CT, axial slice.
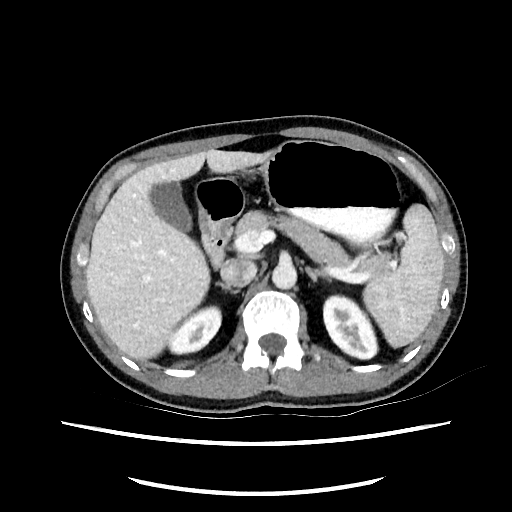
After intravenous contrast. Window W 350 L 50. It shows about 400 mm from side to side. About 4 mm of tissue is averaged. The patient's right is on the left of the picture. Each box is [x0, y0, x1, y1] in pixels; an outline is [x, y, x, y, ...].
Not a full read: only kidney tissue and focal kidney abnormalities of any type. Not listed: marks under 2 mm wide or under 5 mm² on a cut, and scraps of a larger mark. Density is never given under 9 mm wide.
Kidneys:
The right renal parenchyma is at [168, 304, 223, 356], cut through its upper pole. Left kidney tissue: [322, 294, 379, 362]; the slice crosses its upper pole.
No focal lesion is recorded in either kidney on this cut.